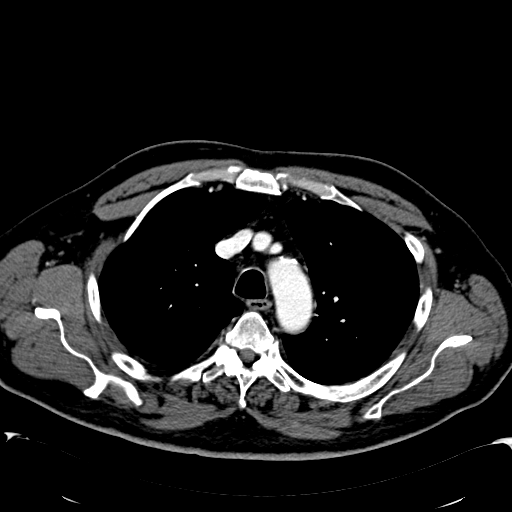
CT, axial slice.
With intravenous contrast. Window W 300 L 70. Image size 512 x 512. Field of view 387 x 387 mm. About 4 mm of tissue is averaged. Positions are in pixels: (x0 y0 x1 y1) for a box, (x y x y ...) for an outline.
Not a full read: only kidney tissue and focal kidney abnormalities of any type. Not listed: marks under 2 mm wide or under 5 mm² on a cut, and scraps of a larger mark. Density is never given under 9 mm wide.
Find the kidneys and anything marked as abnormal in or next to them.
No kidney is on this slice, which lies roughly 19 cm above the level of the kidneys.